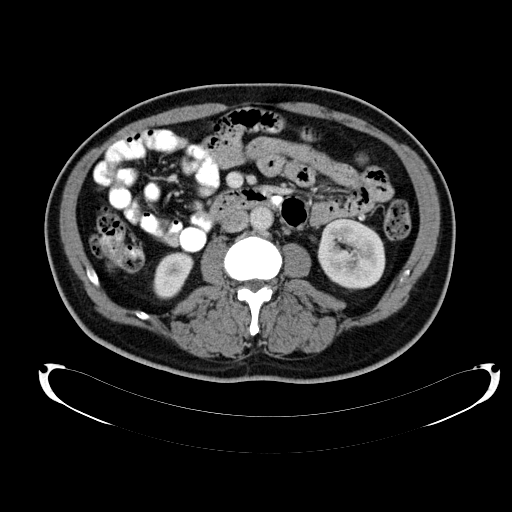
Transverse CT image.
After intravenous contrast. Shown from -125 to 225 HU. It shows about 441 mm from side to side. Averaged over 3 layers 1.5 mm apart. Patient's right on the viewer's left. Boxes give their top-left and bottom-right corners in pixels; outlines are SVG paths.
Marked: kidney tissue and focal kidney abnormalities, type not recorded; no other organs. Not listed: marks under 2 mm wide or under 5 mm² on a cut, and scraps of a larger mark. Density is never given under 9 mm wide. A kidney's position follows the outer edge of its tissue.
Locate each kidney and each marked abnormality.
The right renal parenchyma is at x1=152 y1=251 x2=195 y2=300; the slice crosses its lower pole. Left kidney x1=316 y1=217 x2=387 y2=290.
No focal lesion is recorded in either kidney on this cut.